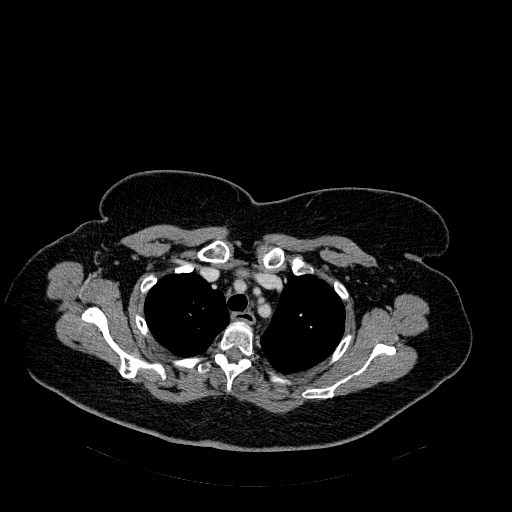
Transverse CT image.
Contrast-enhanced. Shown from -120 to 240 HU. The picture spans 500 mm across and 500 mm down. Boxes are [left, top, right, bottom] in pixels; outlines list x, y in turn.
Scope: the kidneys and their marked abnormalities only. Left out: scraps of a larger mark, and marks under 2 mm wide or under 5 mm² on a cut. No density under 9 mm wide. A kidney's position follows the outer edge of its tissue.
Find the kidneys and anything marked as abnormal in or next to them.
No kidney is on this slice, which lies roughly 21 cm above the level of the kidneys.